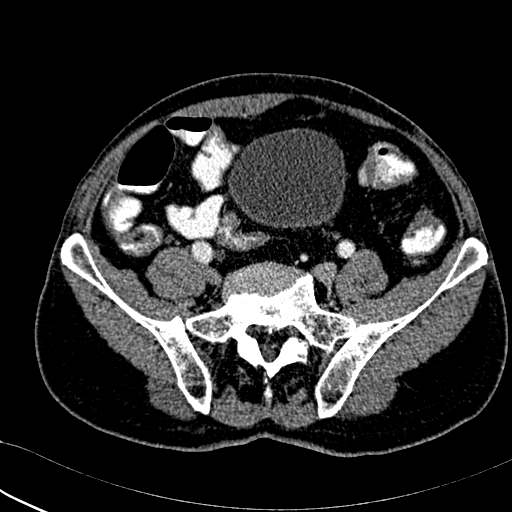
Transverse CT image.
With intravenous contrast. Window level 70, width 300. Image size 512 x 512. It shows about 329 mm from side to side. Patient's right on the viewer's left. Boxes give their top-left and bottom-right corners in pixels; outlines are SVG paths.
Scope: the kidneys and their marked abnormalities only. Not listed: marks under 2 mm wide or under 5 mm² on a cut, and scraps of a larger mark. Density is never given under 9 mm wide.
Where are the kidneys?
No kidney is on this slice, which lies roughly 7 cm below the level of the kidney.
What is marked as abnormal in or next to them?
None.